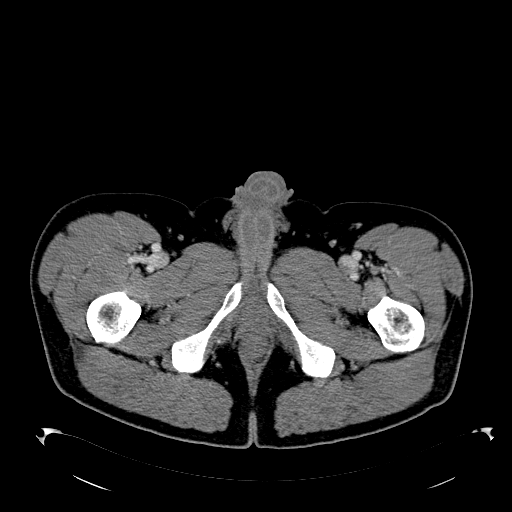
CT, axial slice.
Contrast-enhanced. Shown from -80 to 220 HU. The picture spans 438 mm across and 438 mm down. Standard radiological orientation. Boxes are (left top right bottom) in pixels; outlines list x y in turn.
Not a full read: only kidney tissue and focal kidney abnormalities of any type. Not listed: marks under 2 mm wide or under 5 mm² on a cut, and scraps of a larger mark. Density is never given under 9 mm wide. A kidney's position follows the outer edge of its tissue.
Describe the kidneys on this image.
The slice lies below the level of the kidneys, by about 21 cm; no kidney tissue is cut.